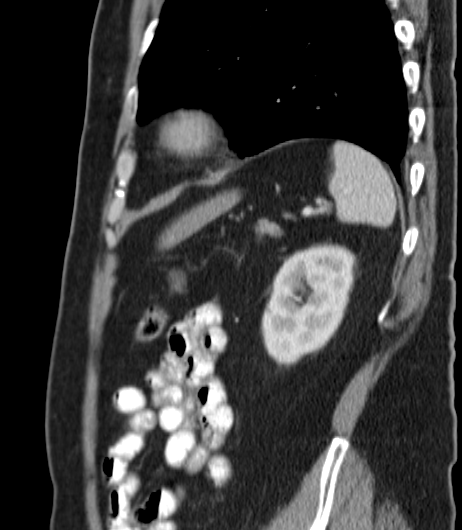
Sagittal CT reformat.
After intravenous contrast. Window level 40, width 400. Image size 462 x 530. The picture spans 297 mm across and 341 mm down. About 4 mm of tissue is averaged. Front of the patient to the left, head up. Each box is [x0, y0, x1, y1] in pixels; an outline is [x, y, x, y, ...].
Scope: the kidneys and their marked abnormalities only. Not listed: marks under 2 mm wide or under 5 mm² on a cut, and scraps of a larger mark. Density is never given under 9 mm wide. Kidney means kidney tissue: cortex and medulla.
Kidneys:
Left kidney tissue: outline [321, 246, 331, 246, 331, 249, 348, 250, 353, 255, 354, 277, 344, 311, 337, 327, 333, 331, 332, 336, 322, 346, 310, 353, 303, 355, 293, 364, 278, 362, 268, 354, 266, 338, 262, 330, 262, 320, 264, 313, 268, 309, 268, 306, 272, 300, 272, 295, 275, 286, 275, 278, 287, 262, 299, 250, 323, 249, 324, 249].